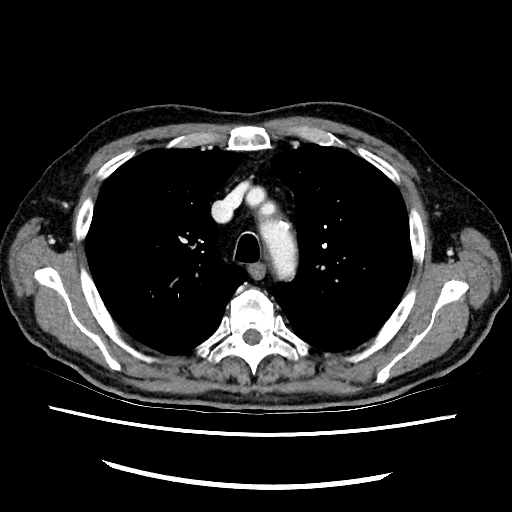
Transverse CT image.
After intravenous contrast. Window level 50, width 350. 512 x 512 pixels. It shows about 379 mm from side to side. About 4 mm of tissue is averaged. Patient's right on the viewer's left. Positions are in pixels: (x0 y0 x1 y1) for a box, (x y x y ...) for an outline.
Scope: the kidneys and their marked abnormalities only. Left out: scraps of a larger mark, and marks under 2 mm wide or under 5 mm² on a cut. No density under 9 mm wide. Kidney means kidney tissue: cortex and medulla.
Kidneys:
This slice is roughly 21 cm above the level of the kidneys and shows no kidney.